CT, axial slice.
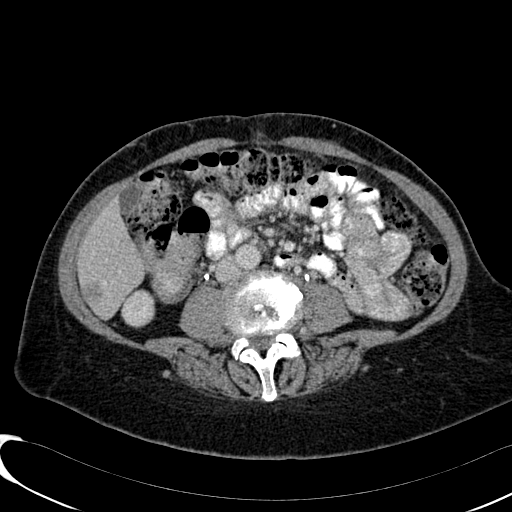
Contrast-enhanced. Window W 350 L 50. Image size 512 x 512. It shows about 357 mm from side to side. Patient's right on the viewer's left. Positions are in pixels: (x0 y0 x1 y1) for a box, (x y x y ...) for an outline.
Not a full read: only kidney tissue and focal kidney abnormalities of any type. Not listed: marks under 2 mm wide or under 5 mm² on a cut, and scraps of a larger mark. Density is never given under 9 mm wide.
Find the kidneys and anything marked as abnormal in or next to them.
Right kidney (121 289 157 328); the slice crosses its lower pole. This cut lies at the very end of the left kidney.
No focal abnormality is recorded in the right kidney on this cut.